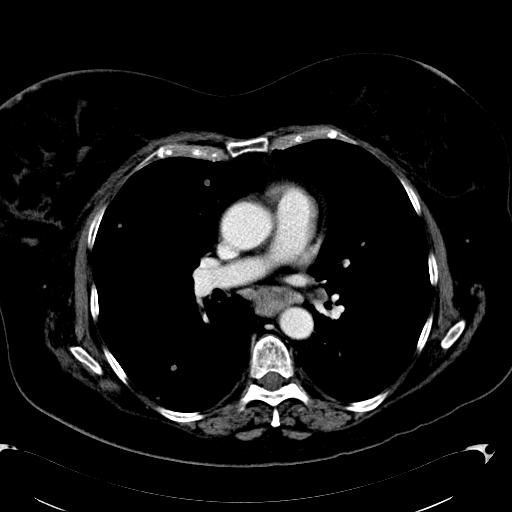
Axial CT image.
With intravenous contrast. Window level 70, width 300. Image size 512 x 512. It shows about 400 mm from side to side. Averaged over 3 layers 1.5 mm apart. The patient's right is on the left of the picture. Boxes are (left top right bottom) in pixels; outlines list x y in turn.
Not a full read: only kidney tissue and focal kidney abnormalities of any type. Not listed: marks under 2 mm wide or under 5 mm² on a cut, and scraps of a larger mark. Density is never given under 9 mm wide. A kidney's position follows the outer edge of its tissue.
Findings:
This slice is about 11 cm above the level of the kidneys and shows no kidney.